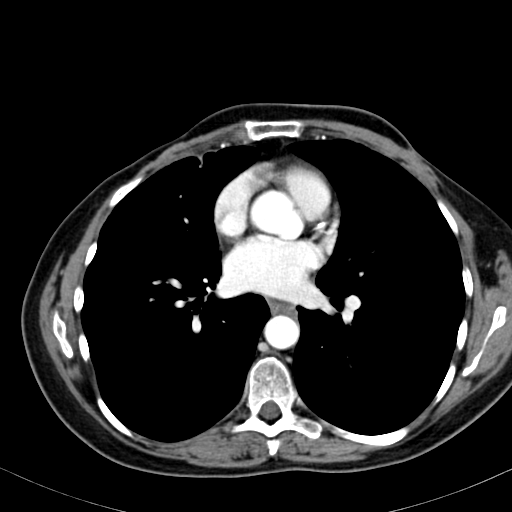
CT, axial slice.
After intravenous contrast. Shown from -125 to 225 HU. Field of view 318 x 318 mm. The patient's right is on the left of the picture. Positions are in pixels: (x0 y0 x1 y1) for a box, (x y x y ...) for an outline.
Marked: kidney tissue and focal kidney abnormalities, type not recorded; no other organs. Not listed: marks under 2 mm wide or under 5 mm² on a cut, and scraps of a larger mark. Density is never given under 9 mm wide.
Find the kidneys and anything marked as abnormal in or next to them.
This slice is roughly 12 cm above the level of the kidneys and shows no kidney.